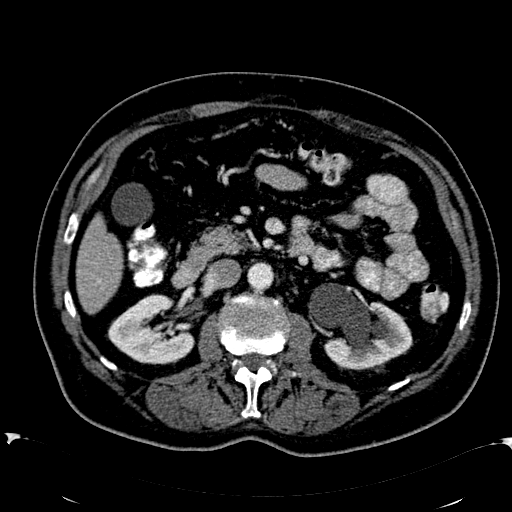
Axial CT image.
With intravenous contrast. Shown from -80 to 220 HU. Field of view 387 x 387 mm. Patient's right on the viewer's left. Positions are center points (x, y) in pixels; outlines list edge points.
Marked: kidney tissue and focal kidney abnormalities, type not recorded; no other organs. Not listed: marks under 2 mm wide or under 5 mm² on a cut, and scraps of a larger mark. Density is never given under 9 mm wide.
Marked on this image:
Right kidney tissue: outline (152, 294) (159, 294) (171, 299) (172, 306) (152, 317) (147, 317) (144, 319) (142, 321) (143, 326) (151, 327) (155, 336) (157, 338) (160, 337) (162, 340) (168, 340) (182, 332) (190, 333) (194, 340) (194, 346) (189, 353) (186, 356) (172, 363) (147, 364) (139, 362) (123, 353) (110, 341) (109, 338) (109, 329) (112, 323) (137, 302), at the level of its interpolar region. Left kidney tissue: outline (372, 303) (383, 304) (404, 320) (411, 333) (411, 347) (405, 353) (390, 360) (388, 363) (375, 366) (373, 368) (356, 369) (341, 367) (337, 365) (331, 361) (325, 352) (325, 343) (328, 340) (333, 338) (341, 339) (345, 344) (350, 347) (355, 348) (386, 335) (387, 331) (385, 327) (381, 321) (369, 310) (369, 306); the slice crosses its interpolar region.
No focal abnormality is recorded in either kidney on this cut.